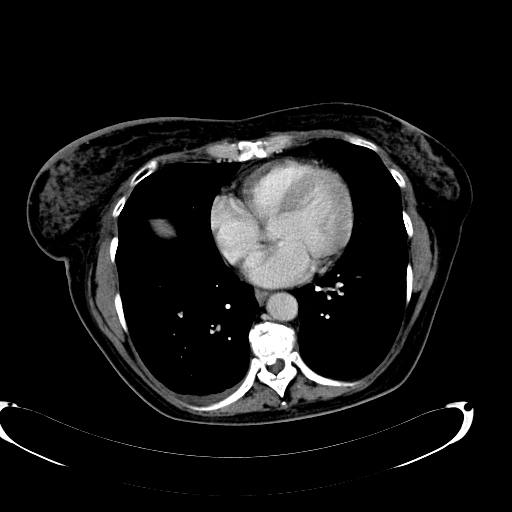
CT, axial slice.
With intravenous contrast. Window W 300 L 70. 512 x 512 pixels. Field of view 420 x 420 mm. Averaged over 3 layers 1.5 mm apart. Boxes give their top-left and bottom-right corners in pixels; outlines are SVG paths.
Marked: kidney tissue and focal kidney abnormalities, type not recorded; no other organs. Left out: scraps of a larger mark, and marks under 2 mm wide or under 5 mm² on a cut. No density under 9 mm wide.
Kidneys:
This slice is roughly 9 cm above the level of the kidneys and shows no kidney.